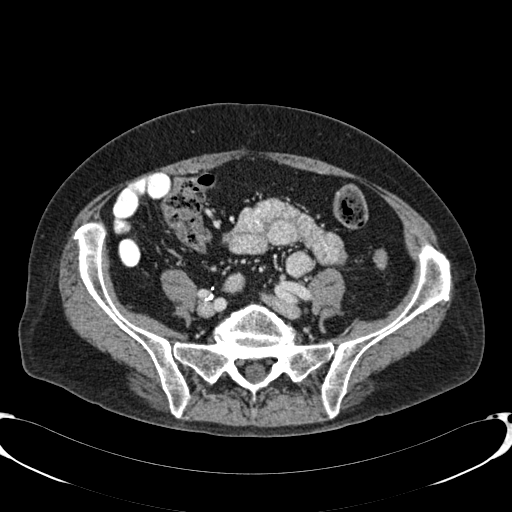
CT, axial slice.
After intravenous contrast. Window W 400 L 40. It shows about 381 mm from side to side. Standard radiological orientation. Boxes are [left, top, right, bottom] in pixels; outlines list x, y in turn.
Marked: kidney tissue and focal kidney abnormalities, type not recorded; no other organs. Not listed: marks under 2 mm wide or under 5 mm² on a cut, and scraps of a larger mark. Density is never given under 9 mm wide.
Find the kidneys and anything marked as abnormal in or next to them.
This slice is about 3 cm below the level of the kidney and shows no kidney.